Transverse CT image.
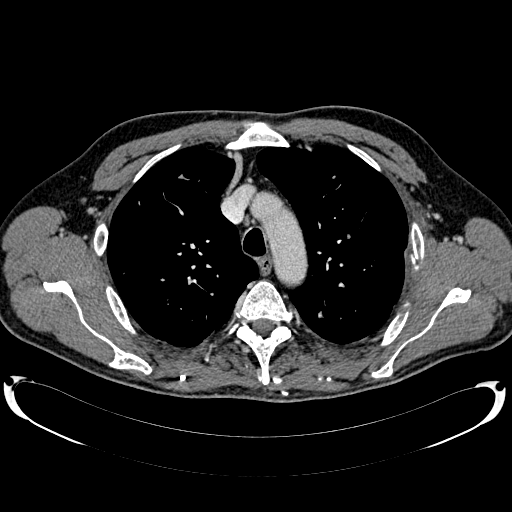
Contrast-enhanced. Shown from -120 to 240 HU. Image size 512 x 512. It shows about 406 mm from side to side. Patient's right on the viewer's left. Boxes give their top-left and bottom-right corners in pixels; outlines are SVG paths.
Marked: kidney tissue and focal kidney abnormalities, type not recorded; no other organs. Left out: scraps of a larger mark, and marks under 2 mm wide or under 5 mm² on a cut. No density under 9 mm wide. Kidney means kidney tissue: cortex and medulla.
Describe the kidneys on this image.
No kidney is on this slice, which lies about 22 cm above the level of the kidneys.